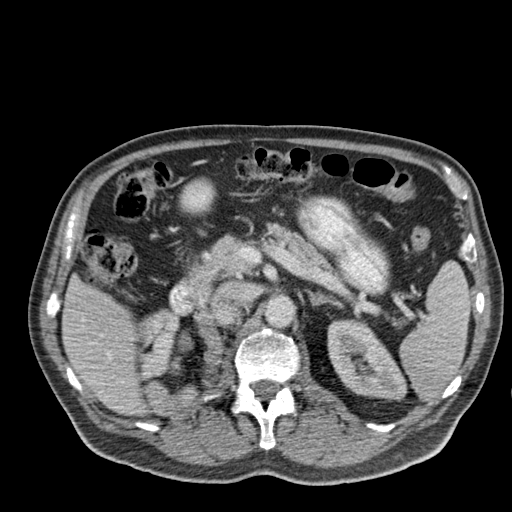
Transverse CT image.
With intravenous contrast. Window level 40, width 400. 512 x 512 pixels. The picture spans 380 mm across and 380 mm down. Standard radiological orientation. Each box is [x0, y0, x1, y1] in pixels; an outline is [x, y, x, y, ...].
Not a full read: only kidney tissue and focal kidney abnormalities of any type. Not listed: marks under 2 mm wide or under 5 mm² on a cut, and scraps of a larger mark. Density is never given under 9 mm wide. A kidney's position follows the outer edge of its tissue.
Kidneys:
Right kidney [211, 300, 240, 328]; the outlined structure lies near the midline and may not be kidney. Left kidney tissue: [327, 320, 408, 401], at the level of its upper pole.
No lesion is recorded in either kidney on this cut.